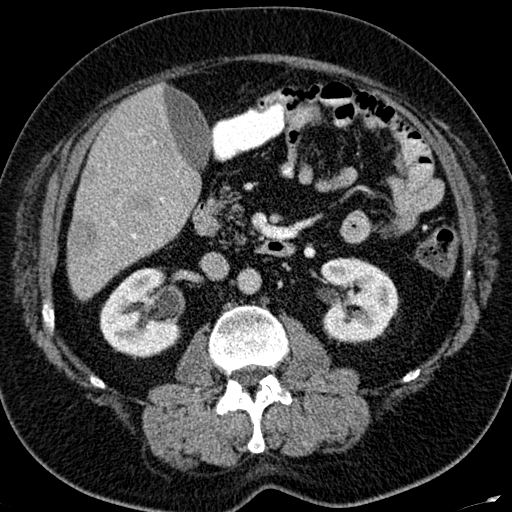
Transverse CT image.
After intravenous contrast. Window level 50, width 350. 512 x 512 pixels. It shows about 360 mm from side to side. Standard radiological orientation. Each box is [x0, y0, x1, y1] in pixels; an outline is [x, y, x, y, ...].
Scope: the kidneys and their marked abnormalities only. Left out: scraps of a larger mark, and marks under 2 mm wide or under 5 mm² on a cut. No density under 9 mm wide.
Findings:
The right renal parenchyma is at [99, 267, 181, 359], cut through its mid portion. Left kidney tissue: [319, 257, 400, 343], cut through its mid portion.
No focal abnormality is marked in either kidney on this image.